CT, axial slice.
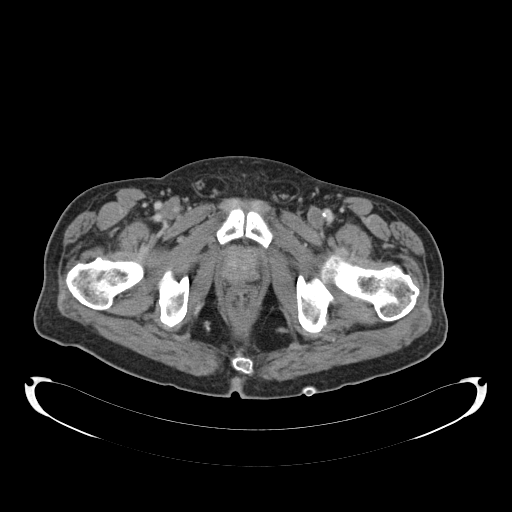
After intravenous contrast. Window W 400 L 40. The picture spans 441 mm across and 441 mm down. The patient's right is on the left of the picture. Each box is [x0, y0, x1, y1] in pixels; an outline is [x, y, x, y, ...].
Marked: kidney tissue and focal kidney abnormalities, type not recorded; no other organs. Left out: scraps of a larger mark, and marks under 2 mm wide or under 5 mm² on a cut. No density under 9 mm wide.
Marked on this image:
This slice is about 14 cm below the level of the kidneys and shows no kidney.